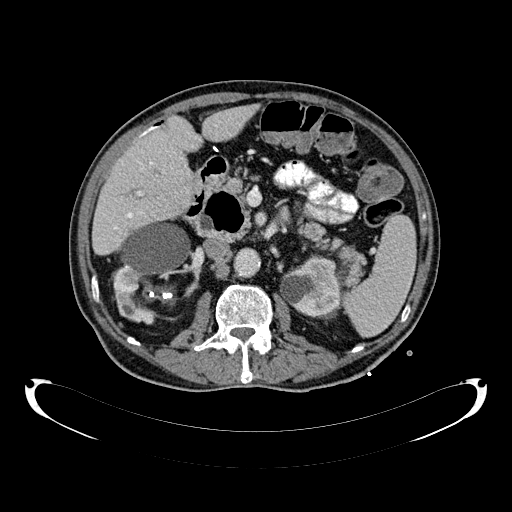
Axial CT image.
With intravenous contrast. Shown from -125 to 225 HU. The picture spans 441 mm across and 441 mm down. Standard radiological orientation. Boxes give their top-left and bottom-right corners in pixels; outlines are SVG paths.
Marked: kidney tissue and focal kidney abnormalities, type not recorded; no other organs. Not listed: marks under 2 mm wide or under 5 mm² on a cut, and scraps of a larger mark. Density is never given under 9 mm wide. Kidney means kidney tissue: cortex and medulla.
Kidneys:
Right kidney tissue: outline M126 266L135 271L151 273L150 276H143L139 280V288L137 291L133 293L134 300L137 307L149 310L154 314V321L149 325L144 322H137L121 317L118 312V306L113 288V277L115 271L116 272L120 268Z. Left kidney tissue: outline M316 256H324L336 264V275L341 288L339 308L337 310L332 311V312L335 313L333 316L334 318L309 317L296 312L298 311L294 310L289 303L300 302L305 295L309 294L312 291L314 286L312 280L305 275H290L284 278L283 276L292 270L300 267L301 264L303 265L309 259Z, cut through its upper third.
[{"finding": "focal lesion", "kidney": "right", "size": "63 x 44 mm", "density": "average density 15 HU, near water density", "location": "outline M155 222L176 224L189 234L191 239V246L188 256L179 267L162 273H144L134 271L128 268L120 258V246L123 240L131 234L132 230L140 229L144 226L150 225Z"},
{"finding": "focal lesion", "kidney": "right", "notes": "only its edge is cut here", "location": "x1=121 y1=303 x2=136 y2=316"},
{"finding": "focal lesion", "kidney": "left", "site": "medial part", "size": "29 x 25 mm", "density": "attenuation near 5 HU, near water density", "location": "x1=280 y1=274 x2=315 y2=304"}]